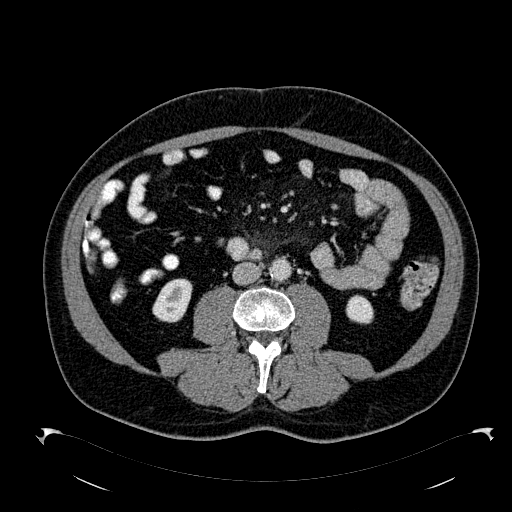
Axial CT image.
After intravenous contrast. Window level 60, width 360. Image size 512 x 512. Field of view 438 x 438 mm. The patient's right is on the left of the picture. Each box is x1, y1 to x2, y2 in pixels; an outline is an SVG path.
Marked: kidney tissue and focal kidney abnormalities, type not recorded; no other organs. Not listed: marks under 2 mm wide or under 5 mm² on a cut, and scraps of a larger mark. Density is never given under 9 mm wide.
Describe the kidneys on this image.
Right kidney x1=151 y1=277 x2=194 y2=324, at the level of its lower third. The left renal parenchyma is at x1=345 y1=295 x2=375 y2=324; the slice crosses its lower third.
No lesion is recorded in either kidney on this cut.